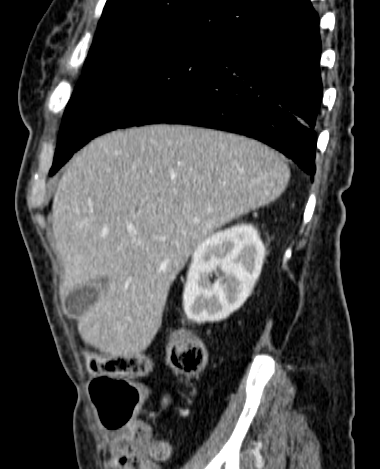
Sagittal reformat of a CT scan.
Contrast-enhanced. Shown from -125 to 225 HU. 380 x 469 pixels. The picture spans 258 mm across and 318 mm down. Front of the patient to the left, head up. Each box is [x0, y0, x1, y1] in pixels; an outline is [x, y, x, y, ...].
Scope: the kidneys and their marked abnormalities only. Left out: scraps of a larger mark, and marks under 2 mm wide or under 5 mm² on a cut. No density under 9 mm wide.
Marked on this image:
Right kidney [181, 222, 267, 325].
No focal abnormality is marked in the right kidney on this image.